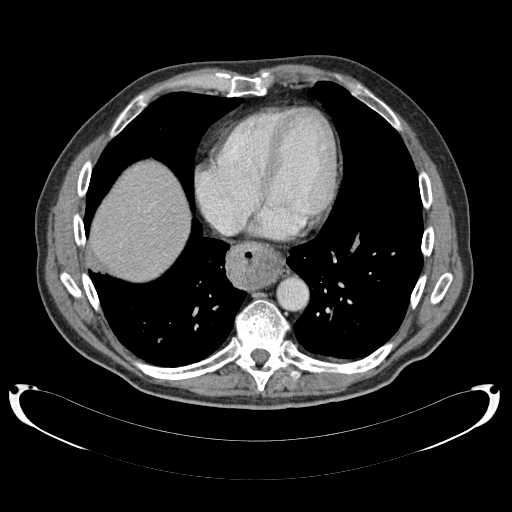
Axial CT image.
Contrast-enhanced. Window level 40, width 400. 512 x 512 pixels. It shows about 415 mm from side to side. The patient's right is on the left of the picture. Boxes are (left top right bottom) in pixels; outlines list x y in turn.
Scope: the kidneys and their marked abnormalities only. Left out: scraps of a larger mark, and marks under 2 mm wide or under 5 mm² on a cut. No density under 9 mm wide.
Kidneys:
The slice lies above the level of the kidneys, by about 9 cm; no kidney tissue is cut.